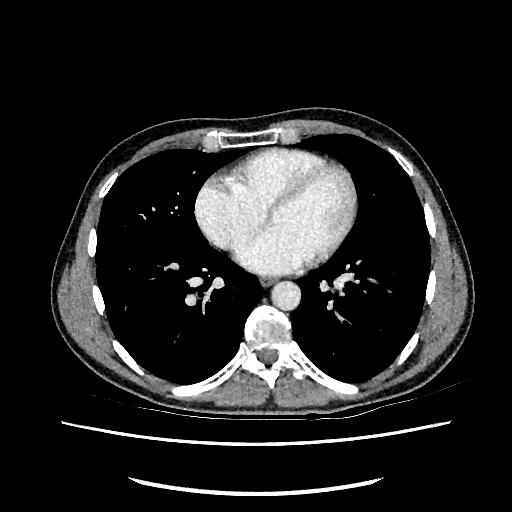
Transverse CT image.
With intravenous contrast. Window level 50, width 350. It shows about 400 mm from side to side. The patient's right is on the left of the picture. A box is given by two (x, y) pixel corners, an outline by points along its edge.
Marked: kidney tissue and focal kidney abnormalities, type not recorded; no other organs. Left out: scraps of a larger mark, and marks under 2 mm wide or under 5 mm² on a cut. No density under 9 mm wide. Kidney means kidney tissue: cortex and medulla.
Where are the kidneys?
No kidney is on this slice, which lies about 11 cm above the level of the kidneys.
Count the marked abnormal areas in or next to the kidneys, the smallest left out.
None.